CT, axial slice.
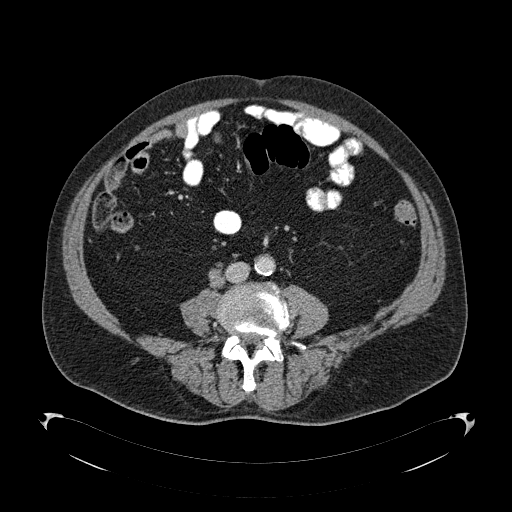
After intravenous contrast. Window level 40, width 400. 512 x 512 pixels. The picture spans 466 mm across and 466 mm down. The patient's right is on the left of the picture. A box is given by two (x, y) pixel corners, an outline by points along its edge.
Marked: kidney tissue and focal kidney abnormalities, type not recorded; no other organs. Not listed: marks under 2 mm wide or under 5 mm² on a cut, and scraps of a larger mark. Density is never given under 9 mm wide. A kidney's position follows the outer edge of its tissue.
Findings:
The slice lies below the level of the kidneys, by about 4 cm; no kidney tissue is cut.